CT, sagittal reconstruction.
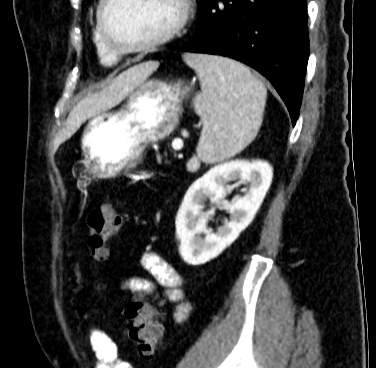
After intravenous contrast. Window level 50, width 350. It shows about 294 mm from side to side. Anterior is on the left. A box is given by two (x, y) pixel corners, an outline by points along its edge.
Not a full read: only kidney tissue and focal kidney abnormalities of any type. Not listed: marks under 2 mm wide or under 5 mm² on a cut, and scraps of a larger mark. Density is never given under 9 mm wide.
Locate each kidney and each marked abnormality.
The left renal parenchyma is at (174, 158)-(275, 266).
No abnormality is recorded in the left kidney on this cut.